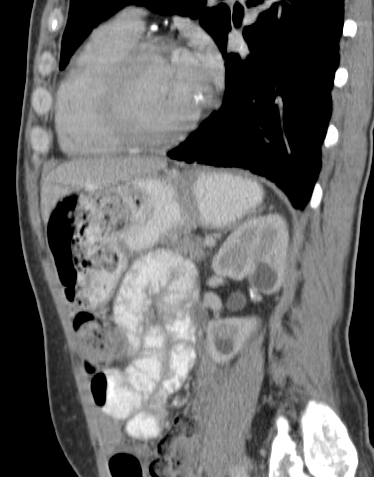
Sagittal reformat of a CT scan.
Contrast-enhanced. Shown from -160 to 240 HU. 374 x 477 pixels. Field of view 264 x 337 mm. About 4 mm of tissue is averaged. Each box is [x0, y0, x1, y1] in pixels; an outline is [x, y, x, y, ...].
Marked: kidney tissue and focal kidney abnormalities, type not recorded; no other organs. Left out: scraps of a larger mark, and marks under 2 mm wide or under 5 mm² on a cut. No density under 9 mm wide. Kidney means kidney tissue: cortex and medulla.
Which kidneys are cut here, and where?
Left kidney tissue: in two parts, outline [248, 316, 258, 317, 259, 326, 240, 351, 231, 360, 225, 363, 218, 363, 211, 360, 206, 340, 207, 325, 209, 321, 221, 320, 224, 318, 241, 318] and outline [269, 213, 279, 214, 284, 217, 288, 229, 289, 260, 283, 287, 278, 292, 273, 294, 266, 294, 262, 291, 271, 288, 276, 280, 275, 273, 267, 265, 263, 263, 260, 263, 258, 265, 256, 272, 251, 280, 233, 280, 228, 276, 222, 277, 217, 275, 212, 267, 213, 257, 224, 241, 240, 225, 246, 221, 249, 221, 258, 216, 267, 216].
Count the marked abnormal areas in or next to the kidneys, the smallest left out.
Two.
- 1.4 x 1.1 cm focal abnormality of the left kidney, lower pole, at [214, 337, 234, 355]; attenuation near 10 HU, near water density.
- Focal abnormality of the left kidney, posterior part, 2.0 x 1.8 cm, at [250, 262, 277, 291]; about 5 HU inside, near water density, hypodense to the adjacent parenchyma (90 HU).